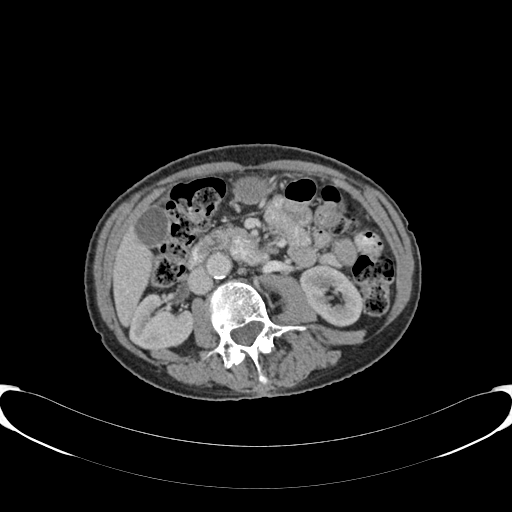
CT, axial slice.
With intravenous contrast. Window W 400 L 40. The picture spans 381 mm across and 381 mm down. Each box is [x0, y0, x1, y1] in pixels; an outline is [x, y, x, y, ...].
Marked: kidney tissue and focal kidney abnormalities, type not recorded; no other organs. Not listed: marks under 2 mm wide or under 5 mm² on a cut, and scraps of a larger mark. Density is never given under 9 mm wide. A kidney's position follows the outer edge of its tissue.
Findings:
Right kidney [127, 293, 195, 352]; the slice crosses its interpolar region. The left renal parenchyma is at [298, 263, 365, 328]; the slice crosses its lower pole.
No focal abnormality is marked in either kidney on this image.